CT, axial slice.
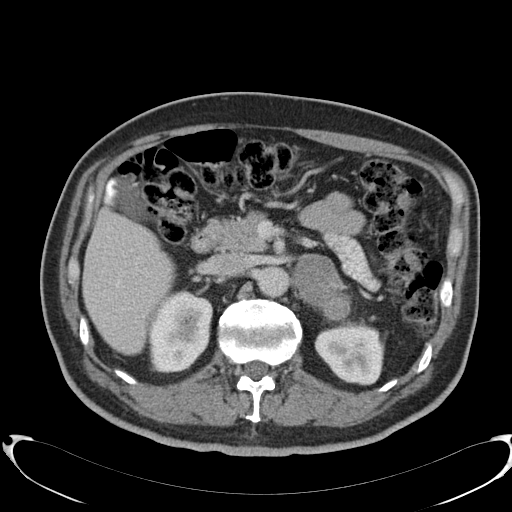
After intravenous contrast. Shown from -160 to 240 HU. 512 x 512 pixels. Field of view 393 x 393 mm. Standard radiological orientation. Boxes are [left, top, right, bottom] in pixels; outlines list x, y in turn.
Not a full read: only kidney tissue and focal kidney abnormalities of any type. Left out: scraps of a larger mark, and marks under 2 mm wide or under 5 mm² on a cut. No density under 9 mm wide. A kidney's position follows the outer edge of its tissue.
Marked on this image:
The right renal parenchyma is at [149, 290, 215, 373]; the slice crosses its upper third. Left kidney tissue: [313, 324, 385, 386], at the level of its upper third.
No abnormality is recorded in either kidney on this cut.